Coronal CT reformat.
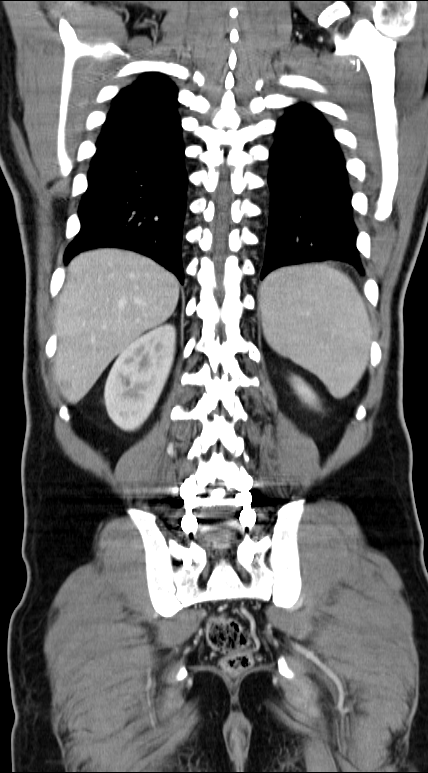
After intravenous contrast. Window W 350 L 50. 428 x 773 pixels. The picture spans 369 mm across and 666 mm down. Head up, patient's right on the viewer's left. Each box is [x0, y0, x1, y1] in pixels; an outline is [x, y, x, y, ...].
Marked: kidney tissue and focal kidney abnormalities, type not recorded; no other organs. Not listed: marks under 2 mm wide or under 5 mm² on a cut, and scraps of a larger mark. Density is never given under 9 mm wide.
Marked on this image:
Right kidney tissue: [102, 323, 177, 433]. Left kidney [293, 379, 319, 408].
No focal abnormality is marked in the left kidney on this image.